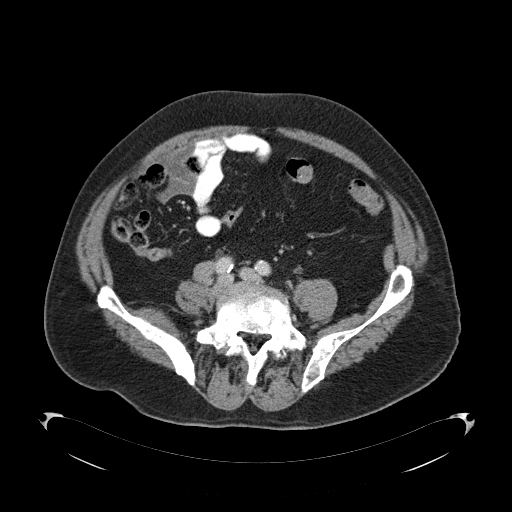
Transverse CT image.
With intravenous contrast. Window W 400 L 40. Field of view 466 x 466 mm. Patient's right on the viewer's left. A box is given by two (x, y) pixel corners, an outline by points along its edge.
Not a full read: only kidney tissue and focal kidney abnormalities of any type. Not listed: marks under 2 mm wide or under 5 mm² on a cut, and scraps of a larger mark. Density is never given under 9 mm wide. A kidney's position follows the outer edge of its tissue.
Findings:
This slice is about 8 cm below the level of the kidneys and shows no kidney.